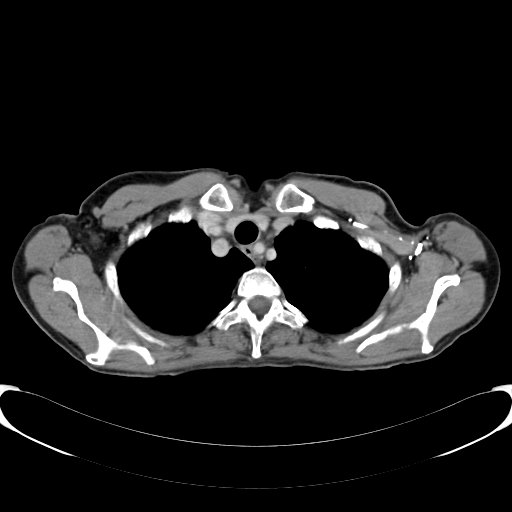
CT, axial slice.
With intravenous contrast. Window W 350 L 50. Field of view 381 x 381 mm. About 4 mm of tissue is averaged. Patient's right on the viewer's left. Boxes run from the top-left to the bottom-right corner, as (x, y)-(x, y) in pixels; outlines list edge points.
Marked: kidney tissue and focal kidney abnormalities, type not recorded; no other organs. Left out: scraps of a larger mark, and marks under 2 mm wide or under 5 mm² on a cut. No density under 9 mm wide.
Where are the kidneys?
This slice is roughly 21 cm above the level of the kidneys and shows no kidney.
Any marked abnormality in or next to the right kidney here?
No.
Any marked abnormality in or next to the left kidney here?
No.